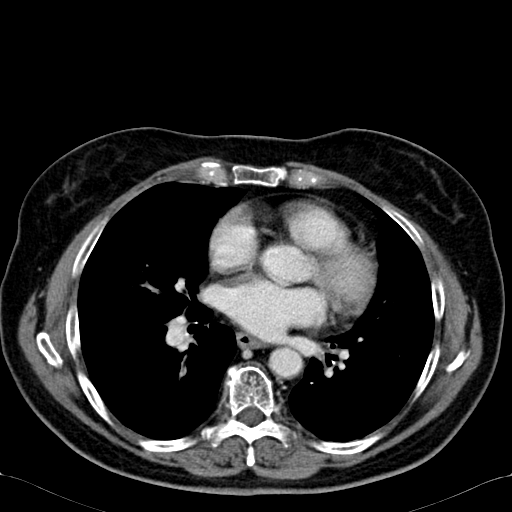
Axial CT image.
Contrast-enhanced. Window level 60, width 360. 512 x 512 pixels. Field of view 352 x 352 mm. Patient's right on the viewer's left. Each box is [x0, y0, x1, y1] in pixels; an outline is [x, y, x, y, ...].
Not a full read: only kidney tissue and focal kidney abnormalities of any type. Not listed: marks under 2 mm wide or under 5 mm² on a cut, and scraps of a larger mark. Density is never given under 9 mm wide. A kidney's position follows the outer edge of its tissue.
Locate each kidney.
The slice lies above the level of the kidney, by roughly 12 cm; no kidney tissue is cut.
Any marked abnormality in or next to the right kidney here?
No.
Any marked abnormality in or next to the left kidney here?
No.